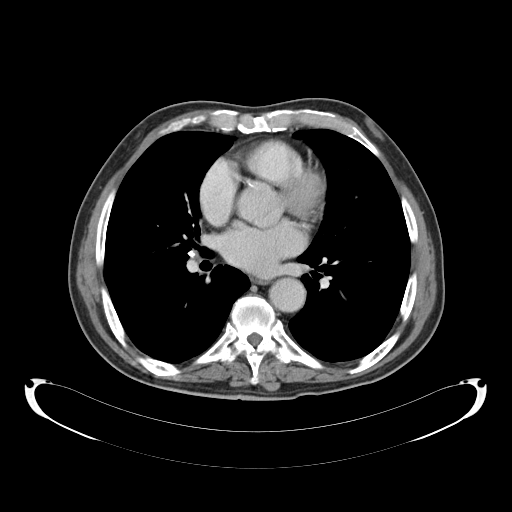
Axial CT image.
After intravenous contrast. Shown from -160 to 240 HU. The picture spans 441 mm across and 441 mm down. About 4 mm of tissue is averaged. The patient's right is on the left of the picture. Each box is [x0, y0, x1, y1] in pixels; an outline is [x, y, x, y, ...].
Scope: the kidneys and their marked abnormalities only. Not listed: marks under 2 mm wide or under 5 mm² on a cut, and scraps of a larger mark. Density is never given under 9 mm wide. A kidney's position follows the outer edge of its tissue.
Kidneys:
No kidney is on this slice, which lies about 11 cm above the level of the kidneys.